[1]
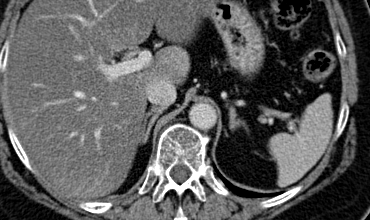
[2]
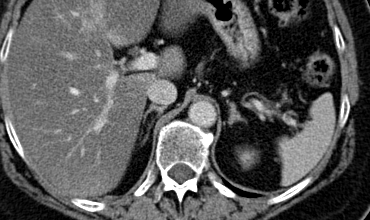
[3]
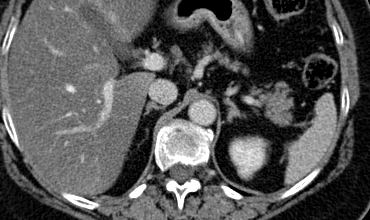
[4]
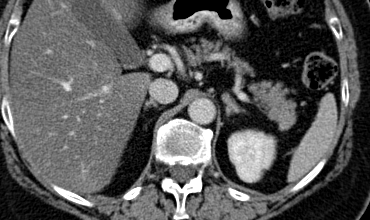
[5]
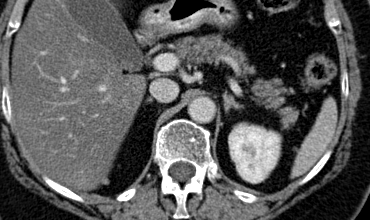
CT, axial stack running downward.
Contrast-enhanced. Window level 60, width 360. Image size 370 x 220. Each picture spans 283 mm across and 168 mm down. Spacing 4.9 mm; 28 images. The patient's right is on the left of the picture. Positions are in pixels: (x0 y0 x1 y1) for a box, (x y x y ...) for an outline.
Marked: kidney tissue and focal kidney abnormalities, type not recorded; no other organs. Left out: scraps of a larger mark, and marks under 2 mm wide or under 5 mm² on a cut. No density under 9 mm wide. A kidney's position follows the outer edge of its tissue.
Left kidney: first seen on image 2. On image 5, left kidney (226 122 283 186). Images 1 to 5: no abnormality recorded.
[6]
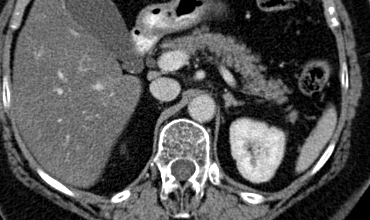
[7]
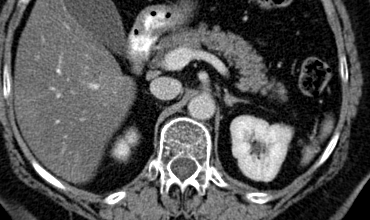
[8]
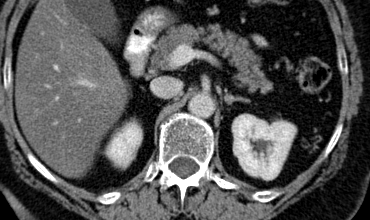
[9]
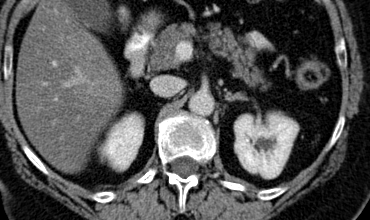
Right kidney: first seen on image 7. Image 7: right kidney (112 127 140 161) and left kidney (228 113 294 184). Images 6 to 9: no abnormality recorded.
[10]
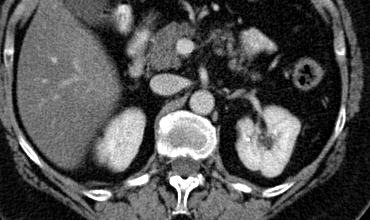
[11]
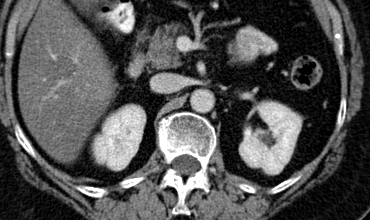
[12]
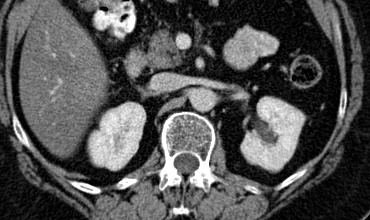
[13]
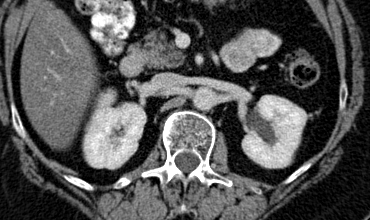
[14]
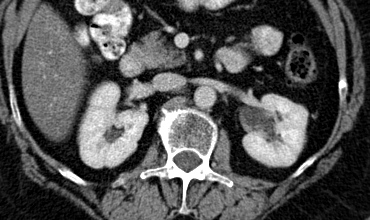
Image 12: right kidney (87 100 148 173) and left kidney (239 94 307 173). No abnormality is marked on images 10 to 14.
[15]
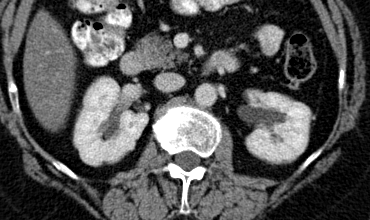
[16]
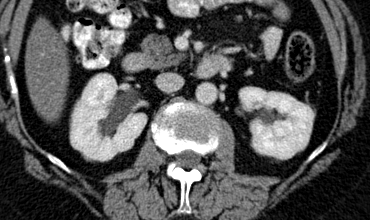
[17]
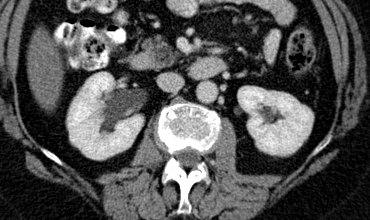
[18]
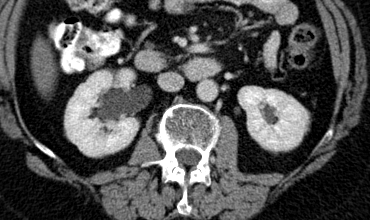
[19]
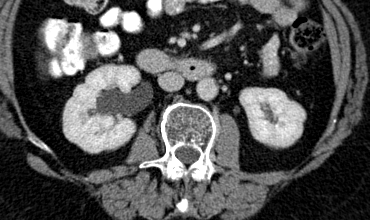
Image 17: right kidney (65 70 146 162) and left kidney (235 83 316 157). No abnormality is marked on images 15 to 19.
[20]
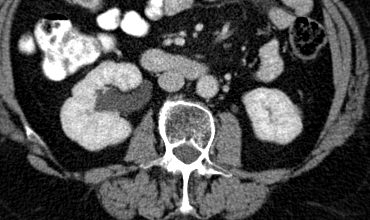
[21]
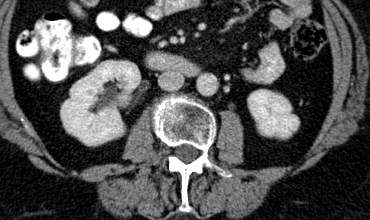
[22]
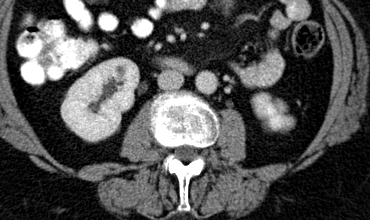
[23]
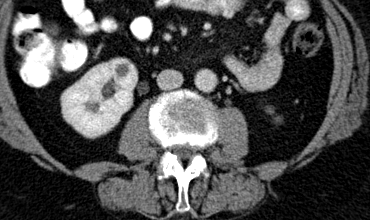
Image 22: right kidney (60 56 141 143) and left kidney (252 92 296 132). Abnormality of the right kidney, anteromedial lower pole, 11 x 10 mm, on images 22 to 23, widest on image 23 at (115 63 130 78); attenuation near 25 HU, lower than the kidney tissue beside it (about 150 HU). The left kidney ends on image 22.
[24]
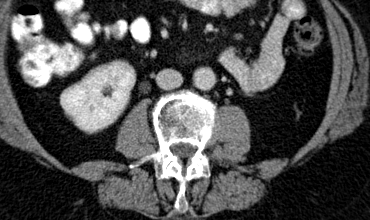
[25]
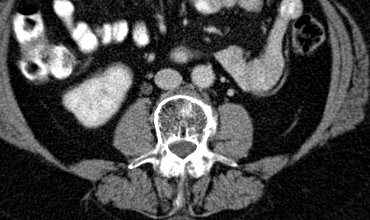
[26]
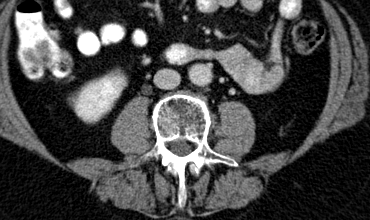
Image 24: right kidney (60 58 138 135).
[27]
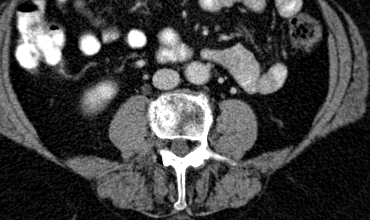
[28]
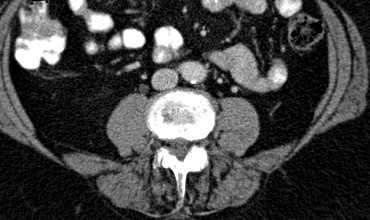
On image 27, right kidney (82 79 119 112). Images 27 to 28: no abnormality recorded. Right kidney: last seen on image 27.
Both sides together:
The right kidney measures about 11.5 cm from pole to pole (tissue volume about 170 mL), with one marked abnormality.
Left kidney: about 11.5 cm long, about 140 mL of kidney tissue, no marked abnormalities.